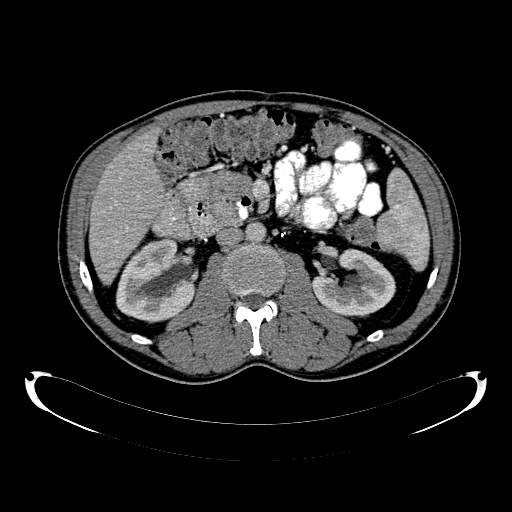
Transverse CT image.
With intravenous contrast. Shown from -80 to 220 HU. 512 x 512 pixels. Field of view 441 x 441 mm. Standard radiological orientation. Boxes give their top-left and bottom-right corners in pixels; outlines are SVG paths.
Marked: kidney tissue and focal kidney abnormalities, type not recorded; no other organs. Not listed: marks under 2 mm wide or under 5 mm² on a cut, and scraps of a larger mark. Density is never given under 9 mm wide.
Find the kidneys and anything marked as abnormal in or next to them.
Right kidney tissue: outline M164 239L172 240L177 246L174 258H172L171 267L162 276L151 281L146 286L145 291L149 294L162 296L176 283L184 279L195 282L193 300L185 309L176 316L168 318L163 321H143L141 319L131 317L122 312L117 307L116 295L121 276L131 258L138 251L151 242H157Z, at the level of its middle third. Left kidney tissue: outline M346 250H358L369 254L371 257L380 262L386 269H388L392 276L394 277L396 286L394 297L382 309L371 313L370 315H339L338 313L333 312L320 303L315 294V290L313 289L312 282L316 276L332 277L333 279L338 280L339 285L343 288L349 277L355 276L359 273L354 269H346L340 265L341 254Z, cut through its middle third.
No focal lesion is recorded in either kidney on this cut.